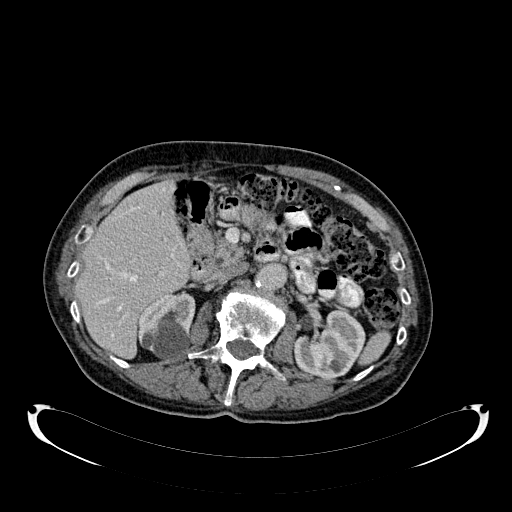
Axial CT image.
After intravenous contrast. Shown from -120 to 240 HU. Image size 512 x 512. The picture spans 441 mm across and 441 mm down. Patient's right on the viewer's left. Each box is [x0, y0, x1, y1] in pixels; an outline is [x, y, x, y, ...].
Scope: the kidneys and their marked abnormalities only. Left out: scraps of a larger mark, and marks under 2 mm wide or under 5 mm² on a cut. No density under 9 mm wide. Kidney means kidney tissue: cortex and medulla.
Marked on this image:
Right kidney tissue: outline [164, 294, 171, 294, 175, 296, 188, 294, 193, 298, 195, 302, 195, 312, 190, 329, 190, 334, 187, 334, 177, 322, 170, 319, 164, 321, 158, 325, 158, 329, 155, 336, 150, 332, 146, 333, 143, 337, 143, 340, 140, 341, 140, 318, 142, 313, 146, 308]. The left renal parenchyma is at [292, 308, 367, 381]; the slice crosses its mid portion.
| Finding and side | Description | Size on this cut | Attenuation | Position |
|---|---|---|---|---|
| focal abnormality, right kidney | - | 1.4 x 1.1 cm | about 5 HU inside, close to water in density, hypodense to the adjacent parenchyma (120 HU) | [140, 331, 154, 349] |
| focal abnormality, right kidney | posterior part | 3.7 x 3.4 cm | attenuation near 10 HU, near water density | outline [171, 319, 178, 322, 190, 335, 191, 343, 189, 344, 189, 351, 187, 353, 186, 358, 162, 361, 161, 358, 153, 353, 155, 335, 158, 328, 158, 324] |
| focal abnormality, left kidney | posterior part | 1.3 x 1.1 cm | about 10 HU inside, close to water in density | [328, 358, 343, 375] |